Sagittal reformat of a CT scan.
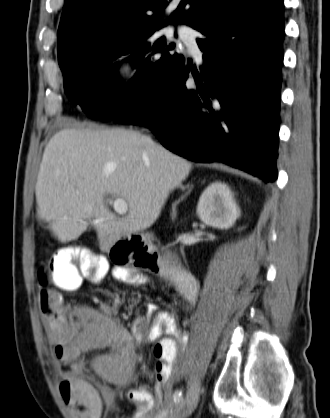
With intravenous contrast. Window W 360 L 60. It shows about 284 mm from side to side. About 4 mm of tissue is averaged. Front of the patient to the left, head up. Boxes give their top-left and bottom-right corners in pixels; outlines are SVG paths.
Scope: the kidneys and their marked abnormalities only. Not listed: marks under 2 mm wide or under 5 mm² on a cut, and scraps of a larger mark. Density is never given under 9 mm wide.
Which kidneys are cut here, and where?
The right renal parenchyma is at x1=195 y1=179 x2=242 y2=232.
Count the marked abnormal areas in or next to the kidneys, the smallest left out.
None to list on this cut.